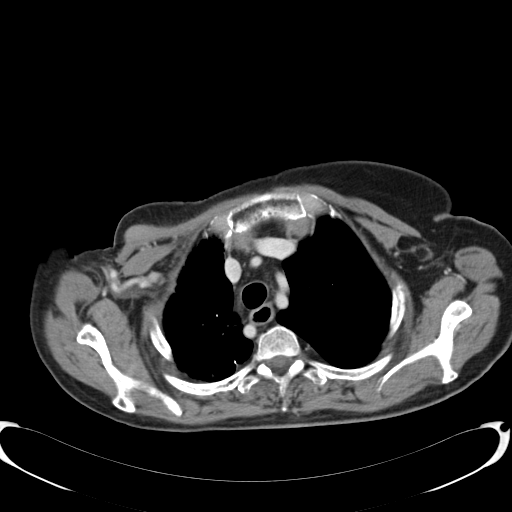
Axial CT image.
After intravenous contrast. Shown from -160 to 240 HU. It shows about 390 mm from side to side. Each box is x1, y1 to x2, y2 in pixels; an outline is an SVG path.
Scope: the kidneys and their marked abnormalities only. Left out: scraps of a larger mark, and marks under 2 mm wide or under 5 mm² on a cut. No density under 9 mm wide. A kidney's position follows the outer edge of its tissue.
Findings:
No kidney is on this slice, which lies roughly 23 cm above the level of the kidney.